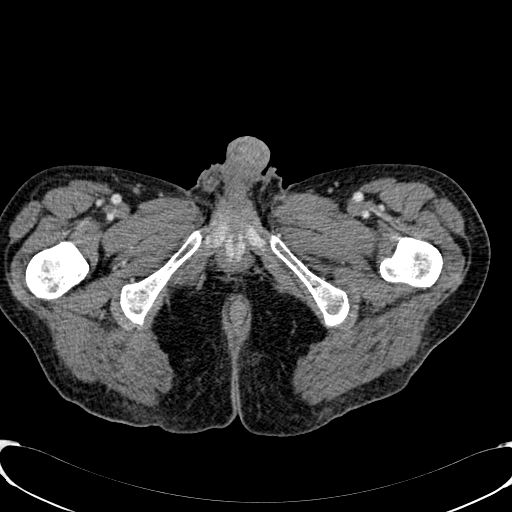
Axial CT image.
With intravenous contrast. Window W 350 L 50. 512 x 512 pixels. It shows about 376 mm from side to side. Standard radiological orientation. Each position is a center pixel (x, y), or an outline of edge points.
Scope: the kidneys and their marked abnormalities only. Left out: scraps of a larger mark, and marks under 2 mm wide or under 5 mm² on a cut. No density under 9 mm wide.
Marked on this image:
No kidney is on this slice, which lies roughly 21 cm below the level of the kidneys.